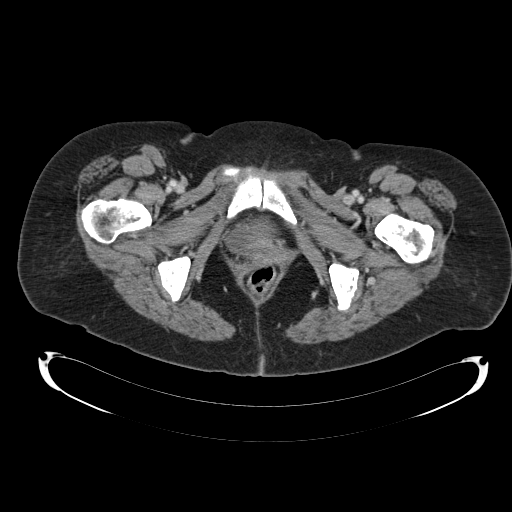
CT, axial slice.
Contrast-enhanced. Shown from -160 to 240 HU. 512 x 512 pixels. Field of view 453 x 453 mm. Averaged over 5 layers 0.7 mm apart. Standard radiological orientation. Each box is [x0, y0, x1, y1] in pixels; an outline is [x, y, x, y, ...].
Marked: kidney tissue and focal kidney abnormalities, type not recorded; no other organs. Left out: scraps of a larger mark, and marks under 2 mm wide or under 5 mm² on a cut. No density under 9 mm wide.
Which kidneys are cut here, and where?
No kidney is on this slice, which lies about 19 cm below the level of the kidneys.
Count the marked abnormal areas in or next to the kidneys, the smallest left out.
None.